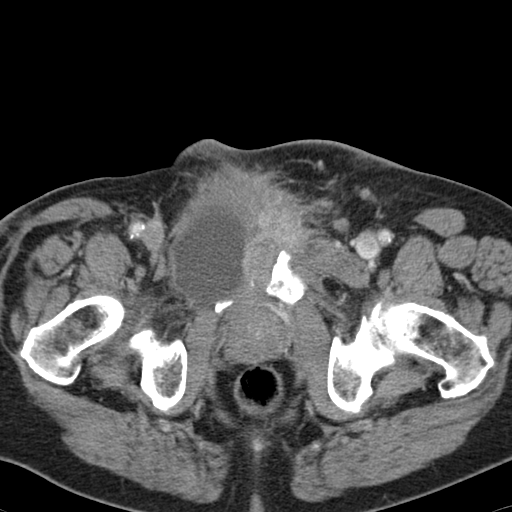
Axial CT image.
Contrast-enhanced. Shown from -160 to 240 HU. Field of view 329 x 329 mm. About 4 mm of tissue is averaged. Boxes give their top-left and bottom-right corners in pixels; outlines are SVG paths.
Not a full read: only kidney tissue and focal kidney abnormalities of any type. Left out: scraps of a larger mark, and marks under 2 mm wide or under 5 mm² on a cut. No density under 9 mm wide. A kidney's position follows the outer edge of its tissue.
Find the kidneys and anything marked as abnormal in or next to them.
The slice lies below the level of the kidneys, by roughly 18 cm; no kidney tissue is cut.